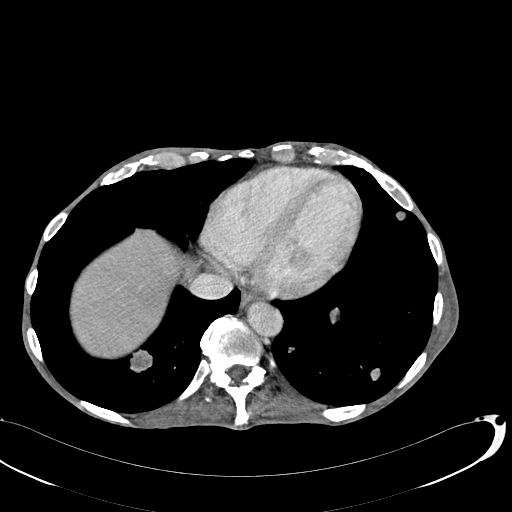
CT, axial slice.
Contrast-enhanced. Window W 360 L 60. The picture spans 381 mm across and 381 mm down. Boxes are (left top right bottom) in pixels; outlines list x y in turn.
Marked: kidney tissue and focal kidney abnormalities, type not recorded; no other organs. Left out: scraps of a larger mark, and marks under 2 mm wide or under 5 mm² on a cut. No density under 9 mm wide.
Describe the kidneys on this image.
The slice lies above the level of the kidney, by about 10 cm; no kidney tissue is cut.